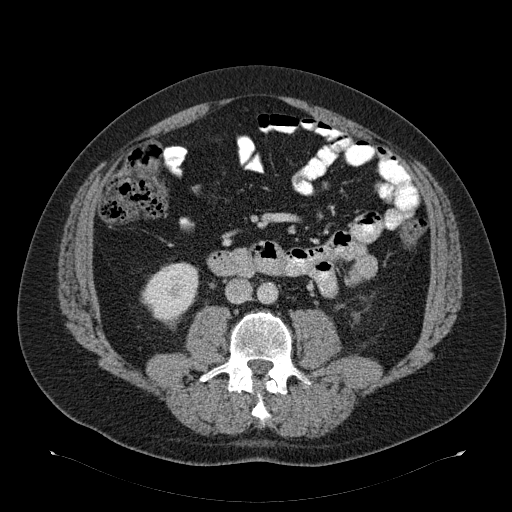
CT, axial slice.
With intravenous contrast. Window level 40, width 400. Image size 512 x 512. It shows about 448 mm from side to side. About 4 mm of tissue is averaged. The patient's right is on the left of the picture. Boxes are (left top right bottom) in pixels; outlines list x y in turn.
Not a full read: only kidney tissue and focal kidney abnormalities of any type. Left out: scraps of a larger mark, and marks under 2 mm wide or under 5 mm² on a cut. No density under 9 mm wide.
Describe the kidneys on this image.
The right renal parenchyma is at (141 261 201 322); the slice crosses its lower third. The left kidney ends at about this level.